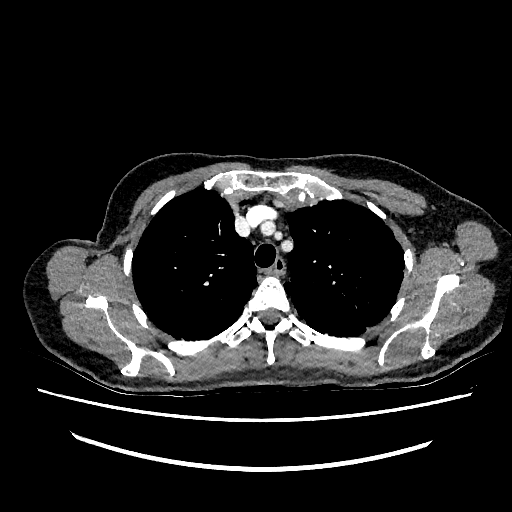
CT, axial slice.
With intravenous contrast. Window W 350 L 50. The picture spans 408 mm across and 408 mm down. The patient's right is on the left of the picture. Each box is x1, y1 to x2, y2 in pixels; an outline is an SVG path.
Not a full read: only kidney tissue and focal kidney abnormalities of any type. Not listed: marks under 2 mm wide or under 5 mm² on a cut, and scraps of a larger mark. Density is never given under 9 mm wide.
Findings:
No kidney is on this slice, which lies about 21 cm above the level of the kidneys.